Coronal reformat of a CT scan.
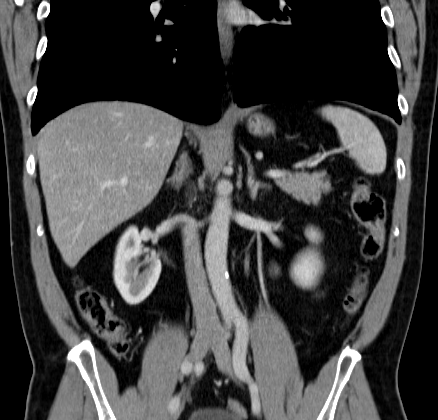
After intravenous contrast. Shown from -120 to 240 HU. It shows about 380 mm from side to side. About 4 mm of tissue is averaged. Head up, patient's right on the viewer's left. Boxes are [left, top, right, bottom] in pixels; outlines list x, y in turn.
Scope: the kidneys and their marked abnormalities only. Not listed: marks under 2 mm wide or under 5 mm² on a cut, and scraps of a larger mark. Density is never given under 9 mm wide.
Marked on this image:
The right renal parenchyma is at [112, 223, 164, 306]. Left kidney tissue: in two parts, outline [302, 251, 316, 251, 316, 253, 319, 255, 319, 259, 321, 261, 321, 267, 323, 269, 320, 273, 319, 278, 315, 281, 314, 287, 311, 287, 307, 289, 305, 287, 302, 287, 300, 285, 294, 283, 293, 273, 291, 271, 294, 266, 293, 263, 296, 260, 296, 258, 302, 253] and outline [309, 228, 313, 228, 319, 231, 320, 240, 318, 242, 314, 242, 310, 240, 306, 235, 306, 231].
No focal abnormality is marked in either kidney on this image.